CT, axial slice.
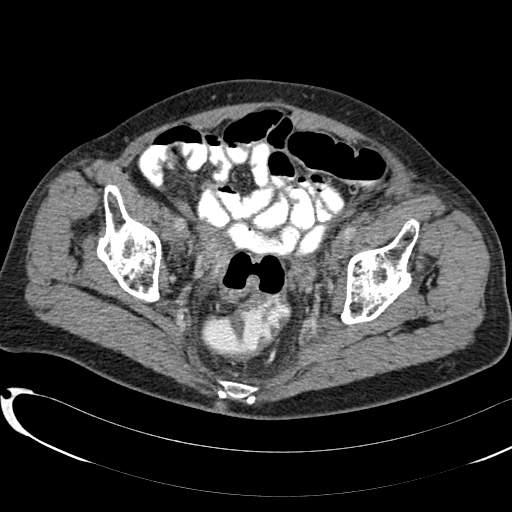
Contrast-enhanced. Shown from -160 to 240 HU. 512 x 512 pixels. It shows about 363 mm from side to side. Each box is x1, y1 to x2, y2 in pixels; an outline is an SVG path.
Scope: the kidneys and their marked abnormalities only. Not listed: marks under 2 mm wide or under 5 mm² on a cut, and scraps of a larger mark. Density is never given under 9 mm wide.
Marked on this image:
No kidney is on this slice, which lies roughly 9 cm below the level of the kidneys.